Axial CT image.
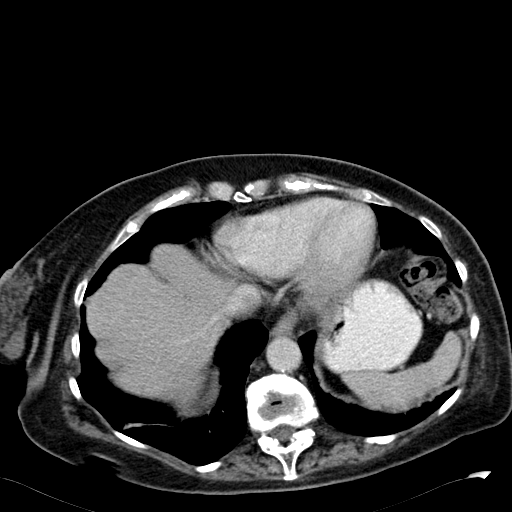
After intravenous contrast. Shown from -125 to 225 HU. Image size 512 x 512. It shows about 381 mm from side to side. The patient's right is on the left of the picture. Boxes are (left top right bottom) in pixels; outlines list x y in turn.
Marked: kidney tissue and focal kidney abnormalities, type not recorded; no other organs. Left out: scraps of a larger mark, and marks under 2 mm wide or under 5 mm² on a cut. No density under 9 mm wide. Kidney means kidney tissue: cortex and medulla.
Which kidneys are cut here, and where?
This slice is less than 3 cm above the level of the kidneys and shows no kidney.
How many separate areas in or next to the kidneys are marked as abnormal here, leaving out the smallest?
None.